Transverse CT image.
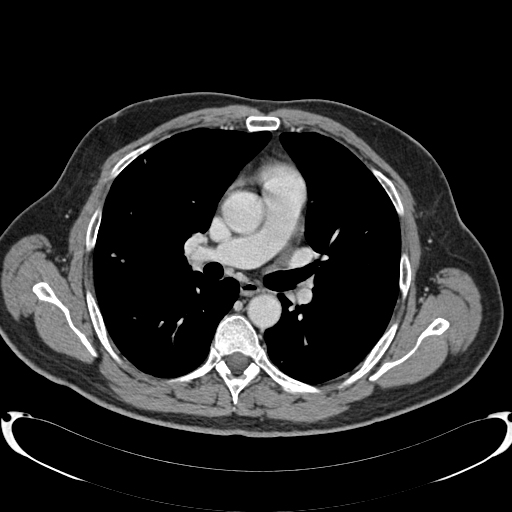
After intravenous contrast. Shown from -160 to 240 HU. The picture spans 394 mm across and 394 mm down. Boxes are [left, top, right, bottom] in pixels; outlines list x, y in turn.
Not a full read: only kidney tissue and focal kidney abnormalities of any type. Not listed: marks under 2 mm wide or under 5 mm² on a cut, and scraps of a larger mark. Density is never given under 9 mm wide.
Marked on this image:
The slice lies above the level of the kidneys, by about 15 cm; no kidney tissue is cut.